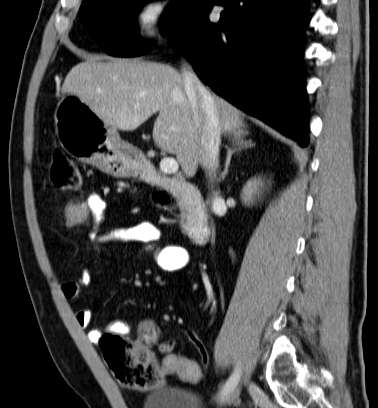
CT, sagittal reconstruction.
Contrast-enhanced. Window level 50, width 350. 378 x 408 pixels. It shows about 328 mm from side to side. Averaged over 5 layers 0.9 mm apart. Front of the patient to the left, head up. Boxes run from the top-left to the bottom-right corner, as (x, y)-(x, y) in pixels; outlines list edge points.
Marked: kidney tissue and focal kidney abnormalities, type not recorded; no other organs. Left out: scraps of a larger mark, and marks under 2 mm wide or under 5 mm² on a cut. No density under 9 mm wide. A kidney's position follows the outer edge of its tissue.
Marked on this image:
The right renal parenchyma is at (240, 178)-(264, 204).
No focal abnormality is marked in the right kidney on this image.